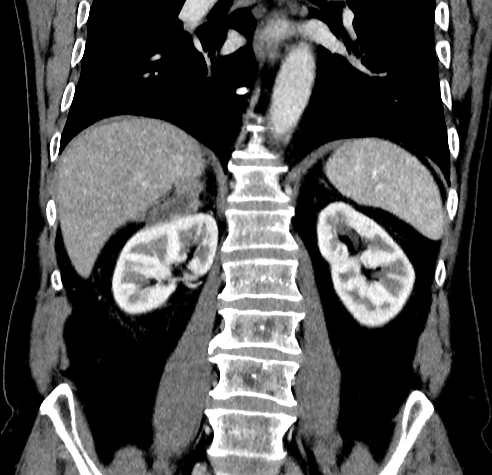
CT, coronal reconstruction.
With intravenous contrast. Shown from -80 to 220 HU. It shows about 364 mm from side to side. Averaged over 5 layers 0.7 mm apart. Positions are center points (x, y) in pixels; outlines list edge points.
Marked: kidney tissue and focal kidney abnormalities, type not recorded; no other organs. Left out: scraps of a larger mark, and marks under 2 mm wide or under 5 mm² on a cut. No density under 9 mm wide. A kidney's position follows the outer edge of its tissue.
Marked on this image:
Right kidney tissue: outline (190, 214) (207, 214) (212, 217) (216, 224) (218, 231) (217, 248) (211, 267) (203, 276) (191, 277) (186, 275) (189, 264) (197, 251) (191, 247) (186, 248) (184, 250) (184, 257) (180, 261) (173, 263) (168, 267) (170, 274) (175, 280) (175, 288) (165, 304) (160, 308) (152, 310) (147, 313) (127, 313) (116, 302) (112, 291) (113, 274) (123, 248) (135, 234) (148, 227) (181, 218). Left kidney tissue: outline (336, 201) (346, 203) (379, 224) (400, 246) (400, 248) (407, 256) (414, 268) (415, 280) (413, 283) (412, 291) (407, 301) (400, 312) (384, 325) (370, 327) (361, 324) (354, 318) (336, 293) (334, 284) (332, 282) (331, 267) (320, 252) (317, 239) (317, 222) (319, 215) (324, 208) (332, 202).
| Finding | Site and notes | Size | Density | Location |
|---|---|---|---|---|
| mass next to the right kidney | probably adrenal | 55 x 23 mm | attenuation near 50 HU, hypodense to the adjacent parenchyma (180 HU) | outline (184, 184) (203, 185) (200, 193) (199, 206) (196, 211) (184, 217) (152, 226) (148, 226) (145, 223) (137, 220) (136, 216) (141, 209) (146, 206) (161, 203) (172, 195) (176, 185) |
The left kidney shows no marked focal lesion here.